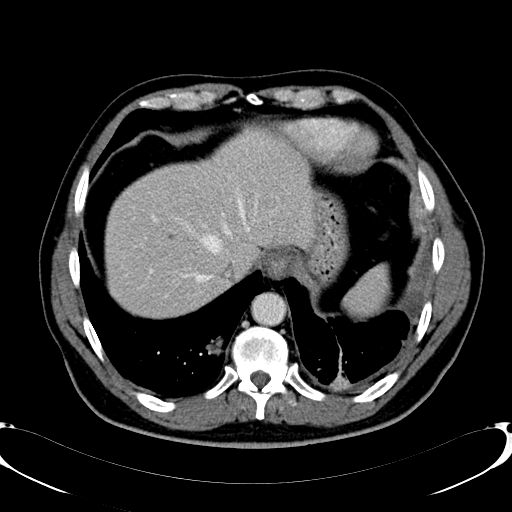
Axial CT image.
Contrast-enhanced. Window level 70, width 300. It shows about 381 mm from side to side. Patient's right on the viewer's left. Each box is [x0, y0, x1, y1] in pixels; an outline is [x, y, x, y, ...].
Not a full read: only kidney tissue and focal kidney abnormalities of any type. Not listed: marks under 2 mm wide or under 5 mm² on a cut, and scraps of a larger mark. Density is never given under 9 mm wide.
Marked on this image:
This slice is about 6 cm above the level of the kidneys and shows no kidney.